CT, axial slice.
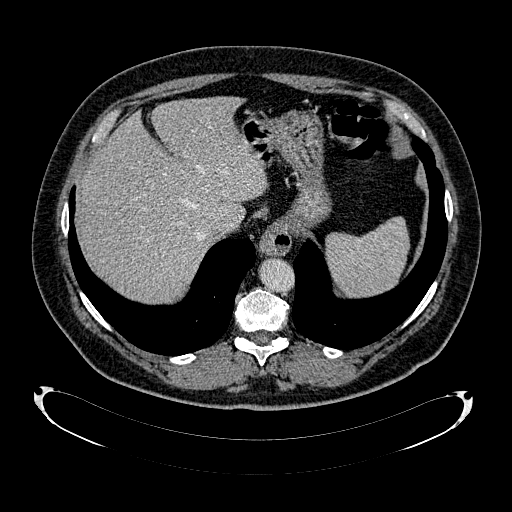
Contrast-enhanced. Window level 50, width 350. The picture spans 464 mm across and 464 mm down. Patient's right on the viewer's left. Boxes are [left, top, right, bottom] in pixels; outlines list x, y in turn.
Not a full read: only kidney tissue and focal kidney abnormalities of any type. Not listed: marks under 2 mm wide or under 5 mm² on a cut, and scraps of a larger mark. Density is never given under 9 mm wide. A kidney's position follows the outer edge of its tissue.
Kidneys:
The slice lies above the level of the kidneys, by about 4 cm; no kidney tissue is cut.